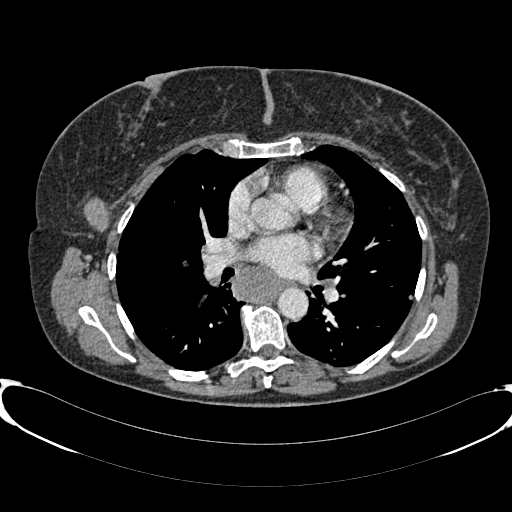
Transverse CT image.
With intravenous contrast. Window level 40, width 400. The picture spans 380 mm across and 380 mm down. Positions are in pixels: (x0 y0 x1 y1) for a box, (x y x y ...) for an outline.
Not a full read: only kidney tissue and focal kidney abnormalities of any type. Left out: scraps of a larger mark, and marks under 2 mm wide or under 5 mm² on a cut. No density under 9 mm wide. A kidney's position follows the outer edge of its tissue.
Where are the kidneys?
The slice lies above the level of the kidneys, by about 10 cm; no kidney tissue is cut.
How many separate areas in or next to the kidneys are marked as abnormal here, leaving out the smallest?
None.